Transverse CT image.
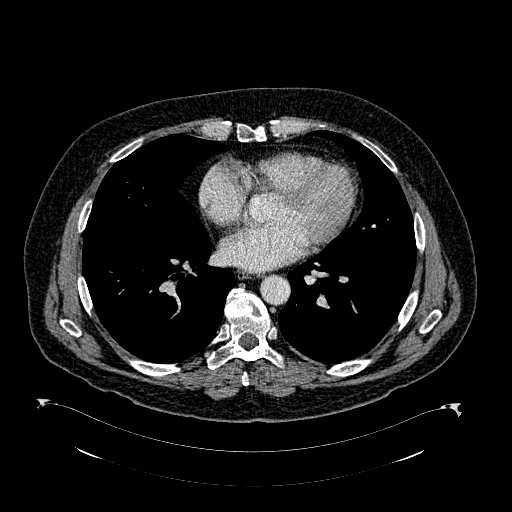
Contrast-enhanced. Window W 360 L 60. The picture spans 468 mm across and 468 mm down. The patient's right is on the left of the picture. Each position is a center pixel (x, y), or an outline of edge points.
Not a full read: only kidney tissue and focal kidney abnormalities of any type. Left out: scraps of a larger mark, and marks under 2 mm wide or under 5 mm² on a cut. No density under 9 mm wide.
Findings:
This slice is about 11 cm above the level of the kidneys and shows no kidney.